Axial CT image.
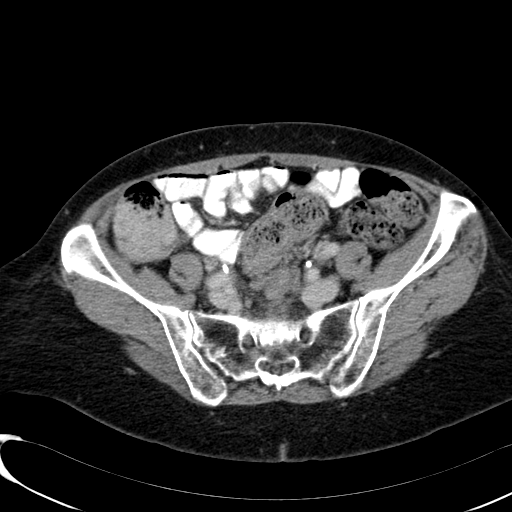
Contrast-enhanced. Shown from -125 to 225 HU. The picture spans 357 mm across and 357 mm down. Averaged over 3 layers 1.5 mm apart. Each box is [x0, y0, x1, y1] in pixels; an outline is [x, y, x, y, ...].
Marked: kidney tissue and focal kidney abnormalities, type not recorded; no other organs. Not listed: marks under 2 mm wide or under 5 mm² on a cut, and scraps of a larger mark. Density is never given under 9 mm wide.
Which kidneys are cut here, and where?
The slice lies below the level of the kidneys, by about 8 cm; no kidney tissue is cut.
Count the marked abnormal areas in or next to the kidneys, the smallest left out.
None.